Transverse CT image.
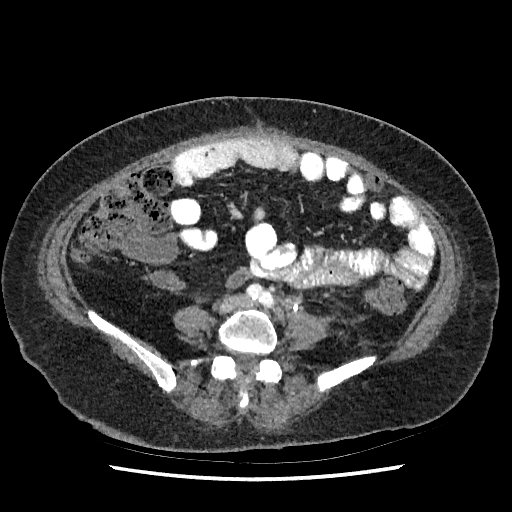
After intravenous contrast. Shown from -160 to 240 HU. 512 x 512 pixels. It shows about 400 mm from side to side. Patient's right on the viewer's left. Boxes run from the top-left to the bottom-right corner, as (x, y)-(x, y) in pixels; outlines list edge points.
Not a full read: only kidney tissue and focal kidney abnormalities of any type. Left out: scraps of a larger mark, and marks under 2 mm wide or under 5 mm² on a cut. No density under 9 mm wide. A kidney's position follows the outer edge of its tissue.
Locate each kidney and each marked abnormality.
No kidney is on this slice, which lies less than 3 cm below the level of the kidneys.